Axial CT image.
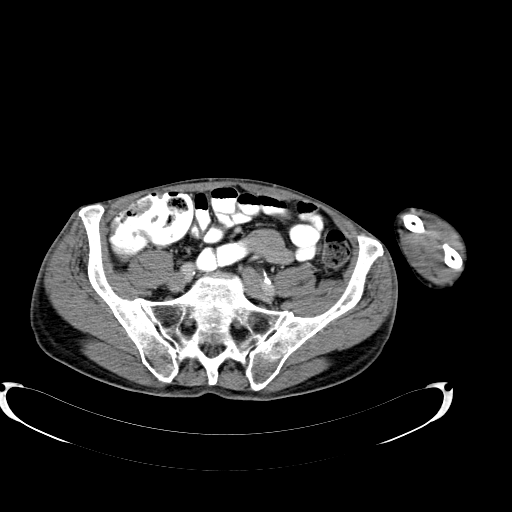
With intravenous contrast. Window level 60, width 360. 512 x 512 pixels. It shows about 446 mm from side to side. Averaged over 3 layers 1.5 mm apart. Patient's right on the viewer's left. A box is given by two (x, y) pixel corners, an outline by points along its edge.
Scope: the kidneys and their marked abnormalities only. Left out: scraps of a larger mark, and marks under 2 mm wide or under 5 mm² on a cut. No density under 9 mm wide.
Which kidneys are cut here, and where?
This slice is about 7 cm below the level of the kidneys and shows no kidney.
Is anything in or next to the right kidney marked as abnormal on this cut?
No.
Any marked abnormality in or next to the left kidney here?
No.